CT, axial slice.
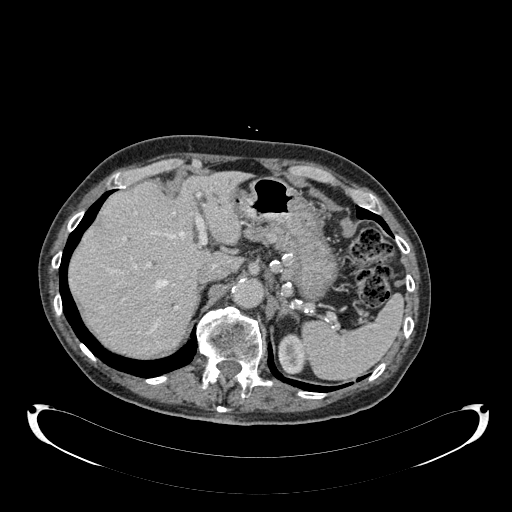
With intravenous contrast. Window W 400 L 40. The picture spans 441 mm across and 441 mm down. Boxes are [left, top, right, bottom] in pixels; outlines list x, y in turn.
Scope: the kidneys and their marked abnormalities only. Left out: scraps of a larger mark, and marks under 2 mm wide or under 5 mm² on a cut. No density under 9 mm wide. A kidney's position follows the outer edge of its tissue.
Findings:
The right kidney is not seen on this cut. Left kidney tissue: [277, 332, 306, 376], cut through its upper pole.
No focal abnormality is recorded in the left kidney on this cut.